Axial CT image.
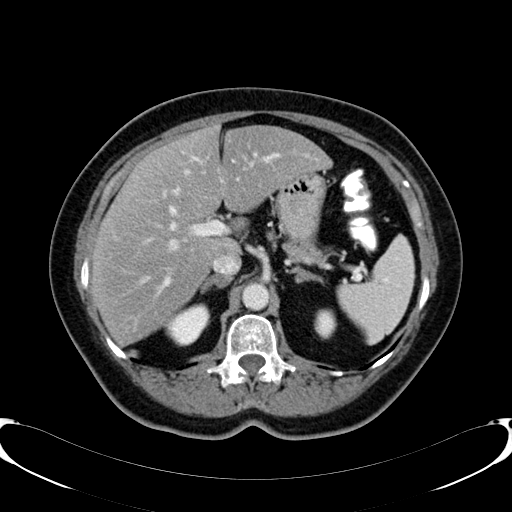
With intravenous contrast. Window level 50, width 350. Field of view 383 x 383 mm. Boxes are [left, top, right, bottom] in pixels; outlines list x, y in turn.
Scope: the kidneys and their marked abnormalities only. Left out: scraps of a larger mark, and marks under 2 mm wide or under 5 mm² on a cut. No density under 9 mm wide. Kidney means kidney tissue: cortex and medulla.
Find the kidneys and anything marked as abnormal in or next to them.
Right kidney tissue: outline [197, 304, 202, 304, 207, 307, 210, 314, 210, 319, 205, 328, 201, 332, 199, 339, 190, 345, 179, 345, 168, 336, 166, 327, 172, 317, 187, 308]; the slice crosses its upper pole. Left kidney tissue: outline [324, 310, 331, 311, 336, 316, 336, 327, 333, 334, 329, 338, 323, 338, 319, 335, 316, 332, 314, 325, 314, 319, 317, 313], cut through its upper pole.
No focal abnormality is marked in either kidney on this image.